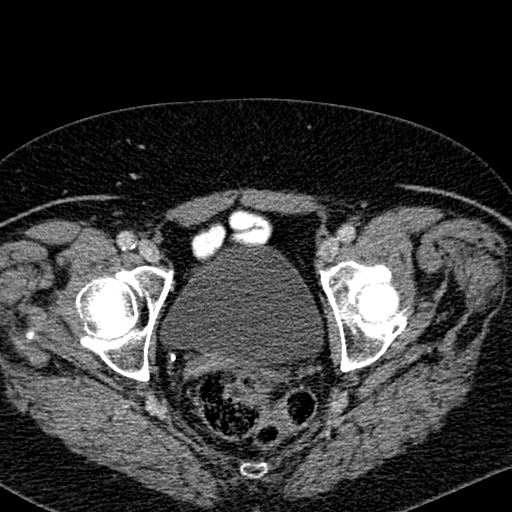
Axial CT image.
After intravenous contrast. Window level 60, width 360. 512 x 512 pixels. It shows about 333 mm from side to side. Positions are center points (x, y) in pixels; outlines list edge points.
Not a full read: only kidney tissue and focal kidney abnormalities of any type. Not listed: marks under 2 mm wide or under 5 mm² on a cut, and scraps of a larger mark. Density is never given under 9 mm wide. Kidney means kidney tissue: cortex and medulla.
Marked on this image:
The slice lies below the level of the kidneys, by roughly 15 cm; no kidney tissue is cut.